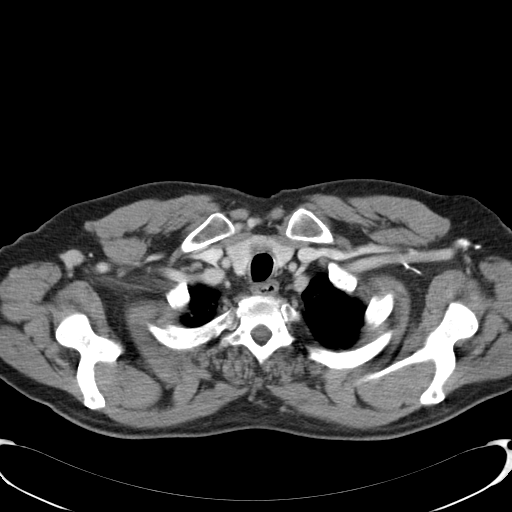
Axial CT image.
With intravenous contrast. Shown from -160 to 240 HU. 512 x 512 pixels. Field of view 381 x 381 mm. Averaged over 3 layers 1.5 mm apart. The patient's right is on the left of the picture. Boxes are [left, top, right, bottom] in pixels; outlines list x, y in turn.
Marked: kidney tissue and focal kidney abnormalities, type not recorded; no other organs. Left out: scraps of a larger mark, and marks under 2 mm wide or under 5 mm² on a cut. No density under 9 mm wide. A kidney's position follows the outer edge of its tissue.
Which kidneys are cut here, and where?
The slice lies above the level of the kidneys, by about 28 cm; no kidney tissue is cut.
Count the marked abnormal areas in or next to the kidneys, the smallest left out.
None.